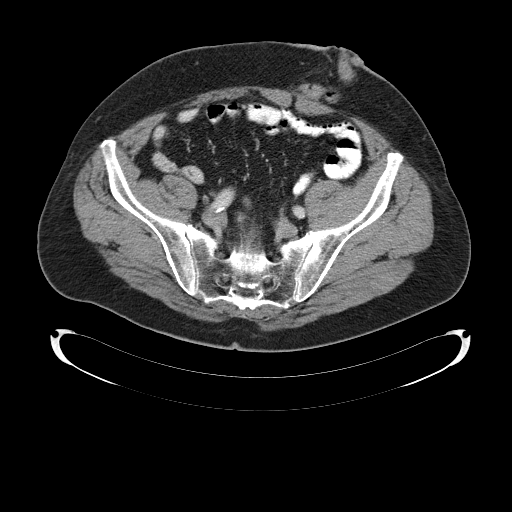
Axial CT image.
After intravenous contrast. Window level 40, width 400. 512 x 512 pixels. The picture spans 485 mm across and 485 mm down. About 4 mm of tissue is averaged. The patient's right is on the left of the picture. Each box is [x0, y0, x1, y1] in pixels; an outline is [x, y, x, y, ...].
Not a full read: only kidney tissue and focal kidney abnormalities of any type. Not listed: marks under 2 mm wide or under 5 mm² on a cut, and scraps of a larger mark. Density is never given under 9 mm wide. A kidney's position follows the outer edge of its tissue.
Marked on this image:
No kidney is on this slice, which lies about 8 cm below the level of the kidneys.